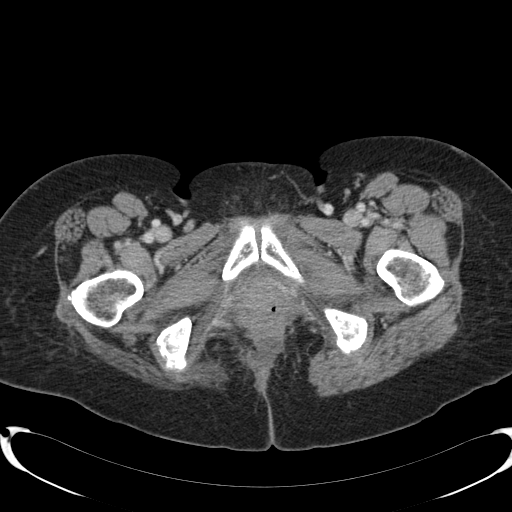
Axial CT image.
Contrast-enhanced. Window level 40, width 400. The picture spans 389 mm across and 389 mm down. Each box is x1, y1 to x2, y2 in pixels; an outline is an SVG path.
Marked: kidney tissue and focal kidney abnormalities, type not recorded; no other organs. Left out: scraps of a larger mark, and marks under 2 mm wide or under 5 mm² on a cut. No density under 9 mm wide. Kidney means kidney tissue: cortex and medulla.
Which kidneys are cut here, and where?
This slice is roughly 22 cm below the level of the kidneys and shows no kidney.
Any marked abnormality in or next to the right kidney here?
No.
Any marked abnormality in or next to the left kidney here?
No.